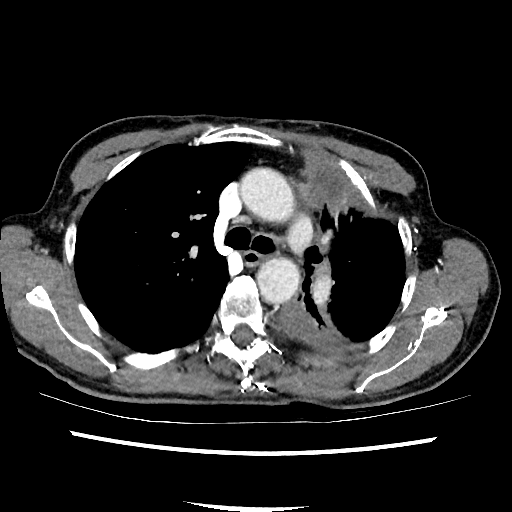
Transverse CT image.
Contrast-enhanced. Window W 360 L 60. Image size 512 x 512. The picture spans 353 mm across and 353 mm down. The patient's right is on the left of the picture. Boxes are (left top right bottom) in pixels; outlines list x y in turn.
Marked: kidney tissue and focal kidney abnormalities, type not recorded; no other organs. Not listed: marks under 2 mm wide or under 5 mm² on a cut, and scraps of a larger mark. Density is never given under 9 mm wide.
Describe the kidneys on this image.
No kidney is on this slice, which lies roughly 16 cm above the level of the kidneys.